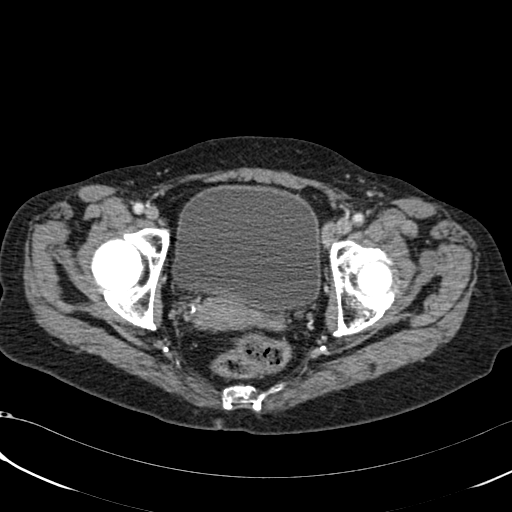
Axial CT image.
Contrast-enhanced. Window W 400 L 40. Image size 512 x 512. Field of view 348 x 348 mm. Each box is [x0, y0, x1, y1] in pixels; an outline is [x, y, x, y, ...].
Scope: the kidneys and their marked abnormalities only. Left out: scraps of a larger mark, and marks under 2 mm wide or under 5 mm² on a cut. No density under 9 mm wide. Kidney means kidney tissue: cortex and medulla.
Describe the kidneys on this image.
No kidney is on this slice, which lies about 14 cm below the level of the kidneys.